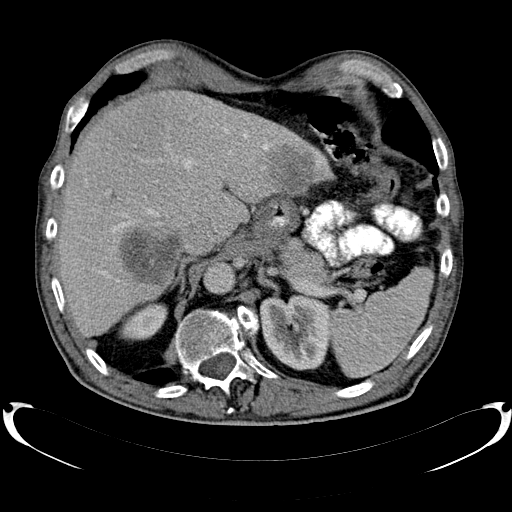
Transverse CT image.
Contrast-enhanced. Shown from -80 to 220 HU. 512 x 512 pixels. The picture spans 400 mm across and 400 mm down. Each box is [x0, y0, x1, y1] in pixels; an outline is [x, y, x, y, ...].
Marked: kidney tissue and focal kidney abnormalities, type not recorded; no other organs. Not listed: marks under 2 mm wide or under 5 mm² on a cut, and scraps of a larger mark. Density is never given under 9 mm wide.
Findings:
The right renal parenchyma is at [120, 304, 168, 340]; the slice crosses its upper pole. Left kidney [259, 295, 331, 372]; the slice crosses its upper pole.
No focal lesion is recorded in either kidney on this cut.